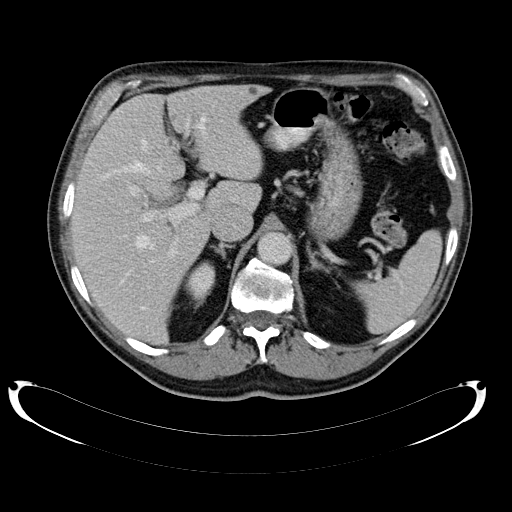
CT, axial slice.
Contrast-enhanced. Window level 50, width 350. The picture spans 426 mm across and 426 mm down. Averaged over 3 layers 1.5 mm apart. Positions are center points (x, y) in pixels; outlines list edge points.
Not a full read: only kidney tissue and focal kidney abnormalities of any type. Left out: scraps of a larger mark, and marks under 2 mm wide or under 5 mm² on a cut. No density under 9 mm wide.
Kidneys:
Right kidney tissue: outline (203, 262) (209, 262) (212, 264) (212, 266) (215, 270) (215, 284) (207, 293) (205, 298) (201, 300) (196, 300) (194, 298) (194, 294) (191, 293) (188, 290) (187, 279) (188, 276), at the level of its upper third. No left kidney on this image.
No focal lesion is recorded in the right kidney on this cut.